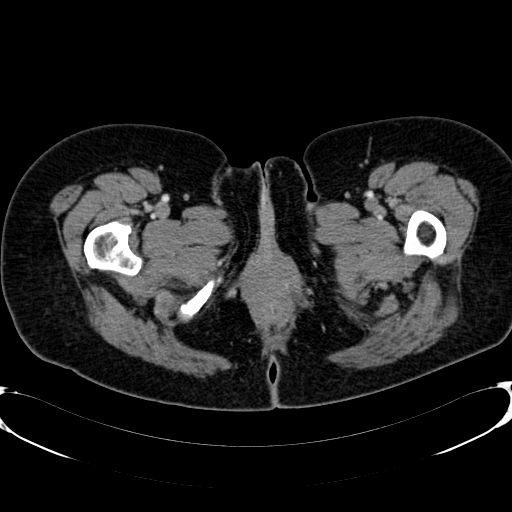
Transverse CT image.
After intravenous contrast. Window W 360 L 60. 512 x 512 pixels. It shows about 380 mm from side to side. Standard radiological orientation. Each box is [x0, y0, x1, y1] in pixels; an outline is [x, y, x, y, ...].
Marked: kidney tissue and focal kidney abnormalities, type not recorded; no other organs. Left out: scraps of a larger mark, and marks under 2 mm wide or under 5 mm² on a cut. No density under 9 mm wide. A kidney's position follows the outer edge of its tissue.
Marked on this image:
The slice lies below the level of the kidney, by about 21 cm; no kidney tissue is cut.